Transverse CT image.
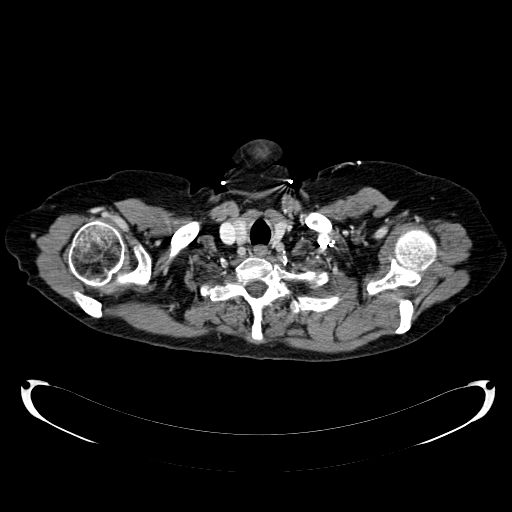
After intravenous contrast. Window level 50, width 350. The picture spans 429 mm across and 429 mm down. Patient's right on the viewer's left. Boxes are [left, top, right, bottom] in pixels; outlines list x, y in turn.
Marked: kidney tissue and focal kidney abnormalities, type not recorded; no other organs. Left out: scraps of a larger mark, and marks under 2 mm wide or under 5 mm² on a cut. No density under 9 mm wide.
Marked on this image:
The slice lies above the level of the kidney, by about 24 cm; no kidney tissue is cut.